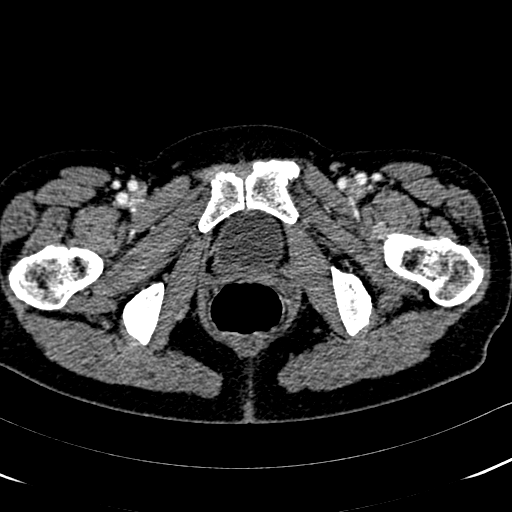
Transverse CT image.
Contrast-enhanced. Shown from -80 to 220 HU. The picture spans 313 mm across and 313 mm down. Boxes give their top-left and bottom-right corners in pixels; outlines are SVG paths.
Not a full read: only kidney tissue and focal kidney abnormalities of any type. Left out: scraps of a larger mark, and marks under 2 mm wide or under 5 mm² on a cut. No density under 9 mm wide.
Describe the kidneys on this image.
No kidney is on this slice, which lies about 20 cm below the level of the kidneys.